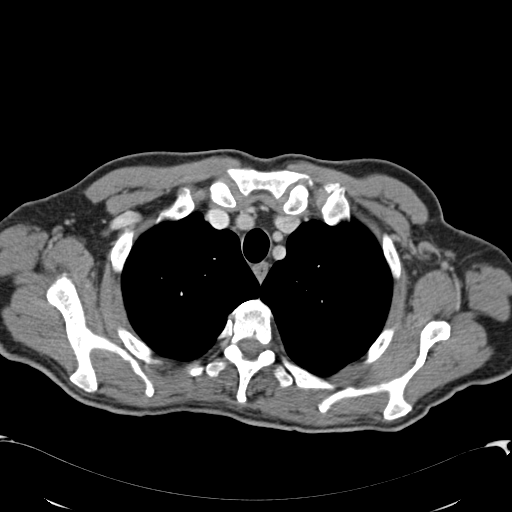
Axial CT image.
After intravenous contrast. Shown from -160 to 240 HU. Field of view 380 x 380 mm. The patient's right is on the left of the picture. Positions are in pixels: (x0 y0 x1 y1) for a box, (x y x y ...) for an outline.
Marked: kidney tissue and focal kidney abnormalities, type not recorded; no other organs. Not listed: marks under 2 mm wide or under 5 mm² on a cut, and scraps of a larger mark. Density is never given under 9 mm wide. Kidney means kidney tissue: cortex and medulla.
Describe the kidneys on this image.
No kidney is on this slice, which lies roughly 22 cm above the level of the kidneys.